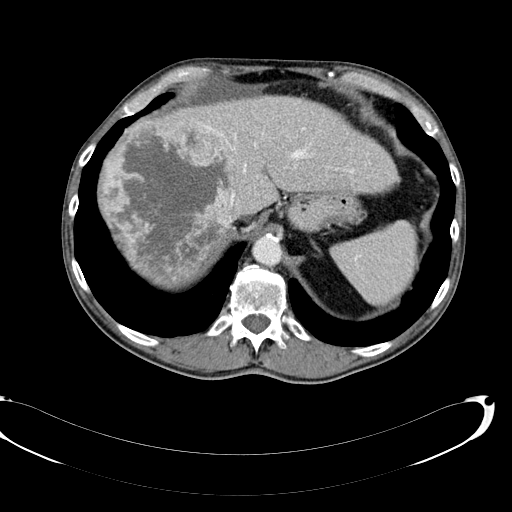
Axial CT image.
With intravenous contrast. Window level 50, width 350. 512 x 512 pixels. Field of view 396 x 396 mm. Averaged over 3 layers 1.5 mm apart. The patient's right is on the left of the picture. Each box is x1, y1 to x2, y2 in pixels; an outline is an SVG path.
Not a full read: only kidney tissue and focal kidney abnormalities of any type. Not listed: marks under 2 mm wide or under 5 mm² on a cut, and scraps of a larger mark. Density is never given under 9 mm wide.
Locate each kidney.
The slice lies above the level of the kidney, by less than 3 cm; no kidney tissue is cut.
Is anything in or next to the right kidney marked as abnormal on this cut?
No.
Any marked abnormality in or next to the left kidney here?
No.